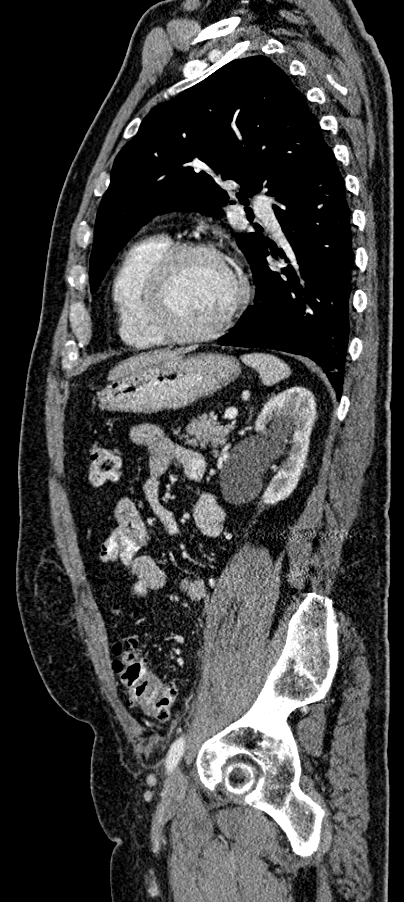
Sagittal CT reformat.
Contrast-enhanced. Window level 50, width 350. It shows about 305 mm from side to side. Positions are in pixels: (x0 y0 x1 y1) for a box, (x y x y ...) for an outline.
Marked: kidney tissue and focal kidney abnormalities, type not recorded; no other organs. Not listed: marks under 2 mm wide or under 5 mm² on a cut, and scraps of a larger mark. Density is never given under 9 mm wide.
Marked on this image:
Left kidney tissue: outline (293 387 303 387 312 393 316 402 316 419 309 437 309 445 304 469 297 485 287 498 275 504 268 505 263 502 263 497 275 474 287 459 289 449 293 441 295 429 284 417 277 418 265 429 264 432 258 432 256 430 256 421 265 404 273 396).
Focal lesion of the left kidney, at (289 390 301 399); seen only at its margin on this cut.